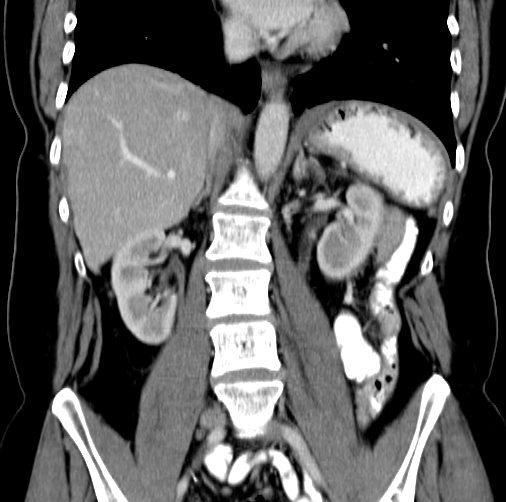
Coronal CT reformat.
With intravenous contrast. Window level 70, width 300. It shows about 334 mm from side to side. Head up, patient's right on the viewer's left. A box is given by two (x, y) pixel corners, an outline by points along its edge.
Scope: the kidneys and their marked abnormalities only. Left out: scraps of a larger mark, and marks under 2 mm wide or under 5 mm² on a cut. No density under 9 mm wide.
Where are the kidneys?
Right kidney tissue: (109, 228)-(179, 347). Left kidney (315, 183)-(385, 281).
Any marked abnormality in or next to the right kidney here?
No. The right kidney shows no marked focal lesion here.
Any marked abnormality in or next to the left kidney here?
No. No focal abnormality is marked in the left kidney on this image.